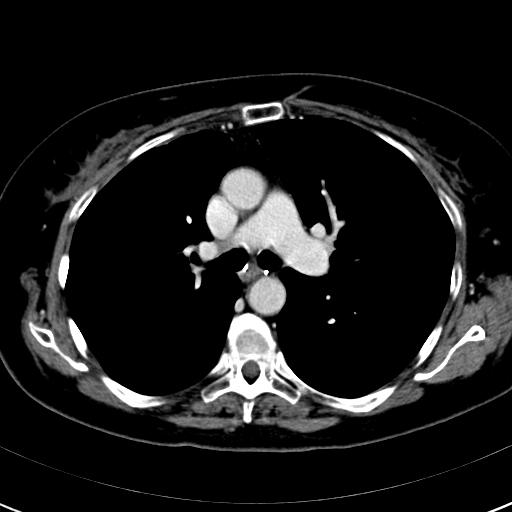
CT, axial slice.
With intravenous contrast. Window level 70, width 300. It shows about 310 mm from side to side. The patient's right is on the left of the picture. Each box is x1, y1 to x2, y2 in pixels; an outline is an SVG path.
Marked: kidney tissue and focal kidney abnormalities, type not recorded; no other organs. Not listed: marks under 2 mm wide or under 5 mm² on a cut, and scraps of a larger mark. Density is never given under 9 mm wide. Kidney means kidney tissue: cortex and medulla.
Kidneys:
No kidney is on this slice, which lies about 14 cm above the level of the kidneys.